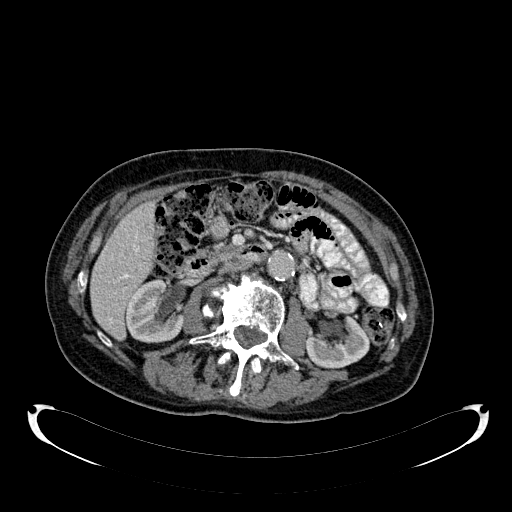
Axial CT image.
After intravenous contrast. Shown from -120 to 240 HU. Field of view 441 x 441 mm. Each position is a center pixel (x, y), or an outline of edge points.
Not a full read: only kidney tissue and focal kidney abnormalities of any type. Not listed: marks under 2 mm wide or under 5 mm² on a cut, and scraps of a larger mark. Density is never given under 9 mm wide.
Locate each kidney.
Right kidney tissue: outline (154, 280) (163, 280) (166, 284) (164, 294) (160, 297) (160, 300) (158, 302) (156, 317) (165, 322) (167, 319) (173, 316) (182, 315) (182, 329) (178, 336) (172, 340) (163, 342) (142, 342) (141, 340) (137, 340) (132, 337) (129, 328) (126, 324) (128, 303) (131, 296) (139, 287) (141, 287) (143, 284) (147, 282), cut through its middle third. Left kidney tissue: outline (347, 317) (352, 317) (366, 332) (369, 338) (369, 349) (367, 354) (359, 361) (354, 362) (351, 365) (344, 368) (331, 369) (317, 366) (309, 358) (307, 351) (308, 338) (316, 337) (325, 341) (328, 345) (333, 346) (343, 344) (344, 342) (345, 343) (346, 338) (348, 336) (348, 328) (345, 321).
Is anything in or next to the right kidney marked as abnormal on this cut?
No. No lesion is recorded in the right kidney on this cut.
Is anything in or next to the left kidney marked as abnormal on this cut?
No. The left kidney shows no marked lesion here.